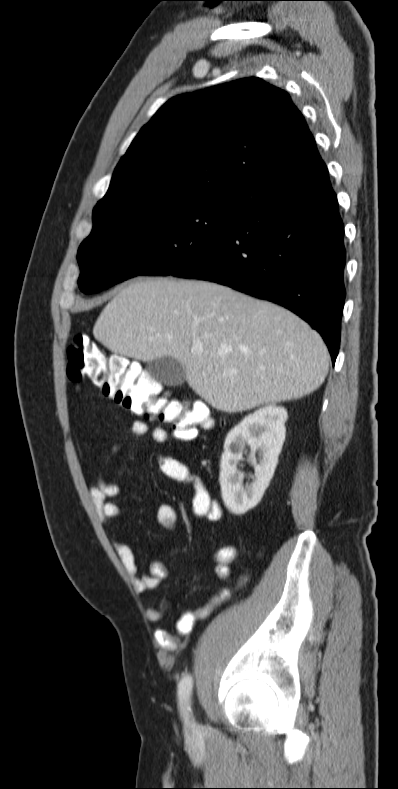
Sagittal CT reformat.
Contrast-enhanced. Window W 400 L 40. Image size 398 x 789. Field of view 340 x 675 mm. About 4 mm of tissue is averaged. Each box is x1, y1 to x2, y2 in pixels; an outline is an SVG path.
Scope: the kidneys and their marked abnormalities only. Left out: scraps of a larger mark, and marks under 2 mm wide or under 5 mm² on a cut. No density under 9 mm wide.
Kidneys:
Right kidney tissue: x1=217 y1=404 x2=290 y2=516.
The right kidney has an abnormality of 10 x 10 mm, anterior interpolar region, at x1=228 y1=441 x2=242 y2=455; mean about 25 HU, darker than the nearby kidney tissue (about 130 HU).